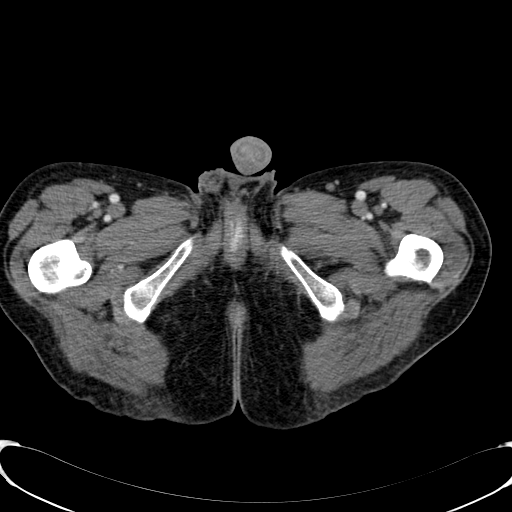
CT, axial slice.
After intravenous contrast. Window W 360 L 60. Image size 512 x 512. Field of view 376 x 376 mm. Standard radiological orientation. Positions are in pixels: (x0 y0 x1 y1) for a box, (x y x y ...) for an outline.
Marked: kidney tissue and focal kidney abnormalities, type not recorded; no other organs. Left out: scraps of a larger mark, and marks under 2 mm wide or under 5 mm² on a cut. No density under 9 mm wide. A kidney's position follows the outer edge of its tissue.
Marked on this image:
This slice is about 22 cm below the level of the kidneys and shows no kidney.